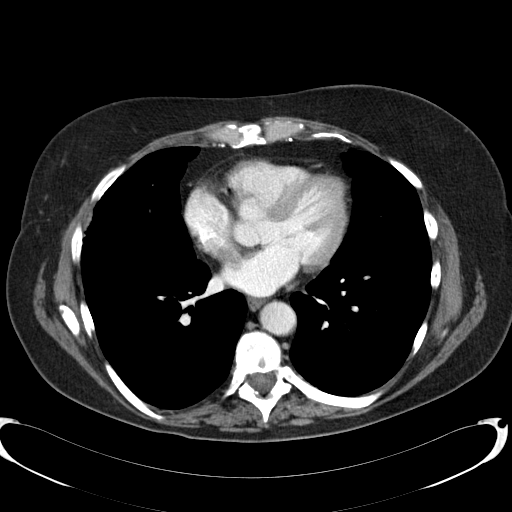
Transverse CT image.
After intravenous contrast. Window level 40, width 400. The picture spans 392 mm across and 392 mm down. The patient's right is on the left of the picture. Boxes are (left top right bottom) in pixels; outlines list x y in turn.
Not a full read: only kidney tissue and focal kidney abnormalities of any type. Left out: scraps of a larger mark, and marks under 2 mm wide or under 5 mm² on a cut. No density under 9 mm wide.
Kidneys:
No kidney is on this slice, which lies about 12 cm above the level of the kidneys.